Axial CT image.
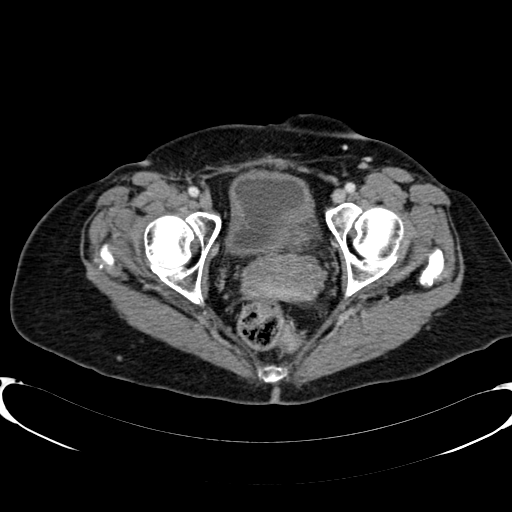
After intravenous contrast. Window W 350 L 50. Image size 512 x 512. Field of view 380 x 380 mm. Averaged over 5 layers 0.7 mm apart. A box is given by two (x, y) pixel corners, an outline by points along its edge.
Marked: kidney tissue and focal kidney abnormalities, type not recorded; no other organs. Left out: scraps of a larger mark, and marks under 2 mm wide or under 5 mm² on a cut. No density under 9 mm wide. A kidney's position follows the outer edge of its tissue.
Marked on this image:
The slice lies below the level of the kidneys, by about 15 cm; no kidney tissue is cut.